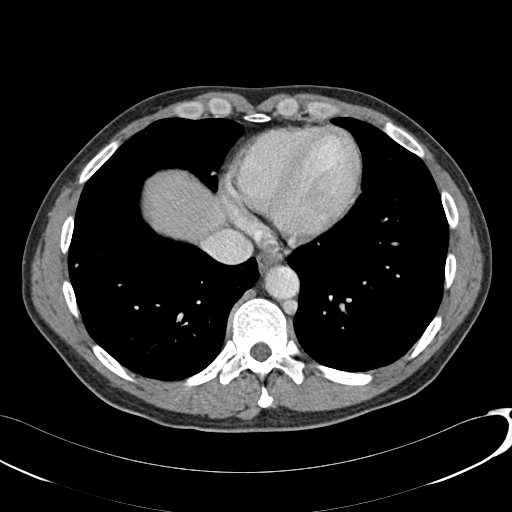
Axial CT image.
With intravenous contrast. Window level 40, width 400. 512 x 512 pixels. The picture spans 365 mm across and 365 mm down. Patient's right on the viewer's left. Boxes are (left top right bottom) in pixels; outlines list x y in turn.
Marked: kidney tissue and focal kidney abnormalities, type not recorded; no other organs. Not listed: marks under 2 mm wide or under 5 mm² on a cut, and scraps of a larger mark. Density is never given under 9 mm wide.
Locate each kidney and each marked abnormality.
This slice is about 7 cm above the level of the kidneys and shows no kidney.